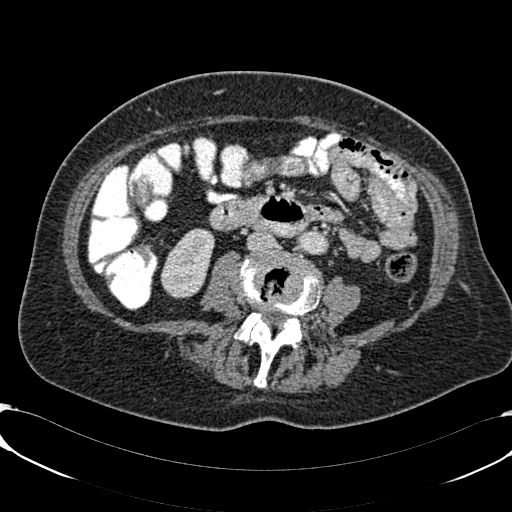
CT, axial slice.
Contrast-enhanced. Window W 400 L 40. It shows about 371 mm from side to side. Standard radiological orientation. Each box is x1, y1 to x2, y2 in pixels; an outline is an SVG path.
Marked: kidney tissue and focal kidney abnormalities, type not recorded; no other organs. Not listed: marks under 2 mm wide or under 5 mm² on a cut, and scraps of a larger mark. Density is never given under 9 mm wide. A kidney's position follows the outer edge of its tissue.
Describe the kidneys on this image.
Right kidney tissue: outline M197 228L209 231L214 238L213 253L206 273L205 280L203 282L202 287L196 294L188 298H172L165 293L161 286L160 275L162 269L173 247L190 231Z; the slice crosses its lower pole. No left kidney on this image.
The right kidney shows no marked lesion here.